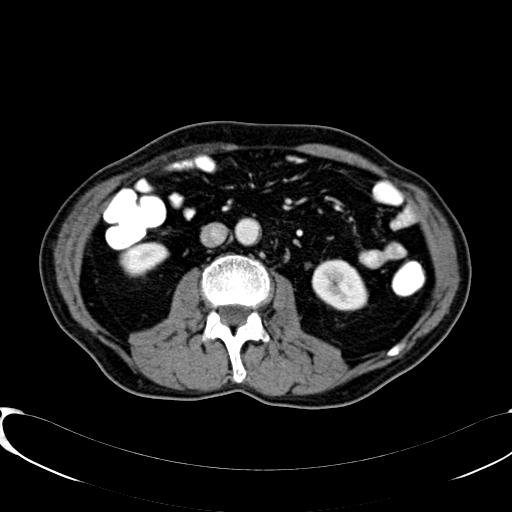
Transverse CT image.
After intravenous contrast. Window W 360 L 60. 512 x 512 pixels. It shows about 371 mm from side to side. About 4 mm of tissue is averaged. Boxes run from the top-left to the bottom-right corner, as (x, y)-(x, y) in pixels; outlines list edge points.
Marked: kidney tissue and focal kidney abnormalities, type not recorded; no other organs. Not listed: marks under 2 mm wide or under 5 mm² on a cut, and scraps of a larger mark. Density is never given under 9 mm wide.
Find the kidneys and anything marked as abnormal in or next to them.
The right renal parenchyma is at (119, 241)-(170, 277), at the level of its lower pole. Left kidney tissue: (310, 257)-(369, 313), at the level of its lower pole.
No focal lesion is recorded in either kidney on this cut.